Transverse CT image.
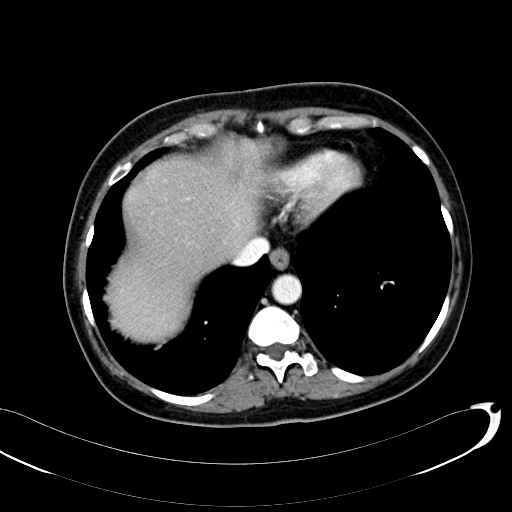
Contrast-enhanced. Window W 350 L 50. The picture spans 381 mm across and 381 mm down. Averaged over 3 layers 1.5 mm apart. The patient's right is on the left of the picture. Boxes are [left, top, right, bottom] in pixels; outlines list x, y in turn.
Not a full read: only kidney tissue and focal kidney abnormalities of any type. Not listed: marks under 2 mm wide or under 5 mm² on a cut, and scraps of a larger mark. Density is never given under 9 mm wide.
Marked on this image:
The slice lies above the level of the kidneys, by roughly 7 cm; no kidney tissue is cut.